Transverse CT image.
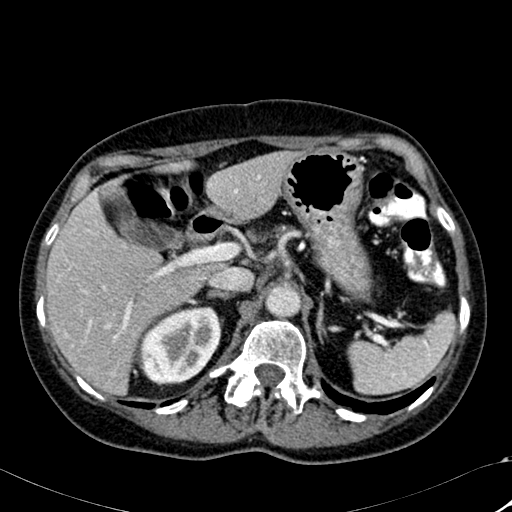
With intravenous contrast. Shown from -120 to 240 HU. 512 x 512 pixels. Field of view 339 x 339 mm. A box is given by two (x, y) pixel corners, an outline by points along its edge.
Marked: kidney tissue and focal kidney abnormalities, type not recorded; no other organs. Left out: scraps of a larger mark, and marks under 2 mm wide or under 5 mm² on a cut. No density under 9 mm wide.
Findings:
Right kidney (139, 305)-(222, 386), at the level of its upper third. The left kidney is not seen on this cut.
| Finding and side | Description | Size on this cut | Attenuation | Position |
|---|---|---|---|---|
| focal lesion, right kidney | seen only at its margin on this cut | - | - | (146, 352)-(153, 359) |